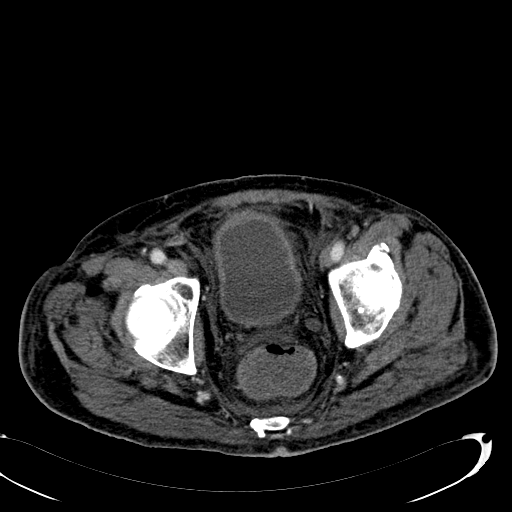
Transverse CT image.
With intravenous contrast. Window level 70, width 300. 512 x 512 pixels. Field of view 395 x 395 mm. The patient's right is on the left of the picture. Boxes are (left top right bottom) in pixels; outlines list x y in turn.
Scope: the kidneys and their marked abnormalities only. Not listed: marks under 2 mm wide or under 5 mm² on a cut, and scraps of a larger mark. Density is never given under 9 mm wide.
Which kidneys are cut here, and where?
The slice lies below the level of the kidneys, by roughly 10 cm; no kidney tissue is cut.
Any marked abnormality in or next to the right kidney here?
No.
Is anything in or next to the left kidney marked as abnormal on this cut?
No.